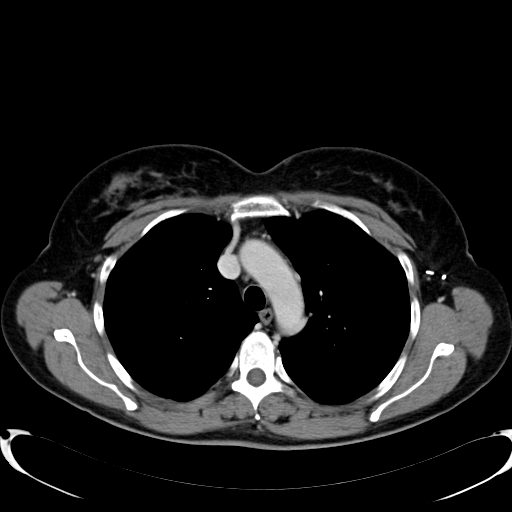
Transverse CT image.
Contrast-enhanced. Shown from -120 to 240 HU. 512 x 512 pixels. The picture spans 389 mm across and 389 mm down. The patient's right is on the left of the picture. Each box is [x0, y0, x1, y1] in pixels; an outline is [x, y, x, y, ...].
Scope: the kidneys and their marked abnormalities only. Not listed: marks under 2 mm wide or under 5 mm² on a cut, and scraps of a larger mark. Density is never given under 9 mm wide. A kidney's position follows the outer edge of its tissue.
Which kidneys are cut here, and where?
This slice is roughly 18 cm above the level of the kidneys and shows no kidney.
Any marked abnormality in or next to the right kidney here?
No.
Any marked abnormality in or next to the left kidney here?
No.